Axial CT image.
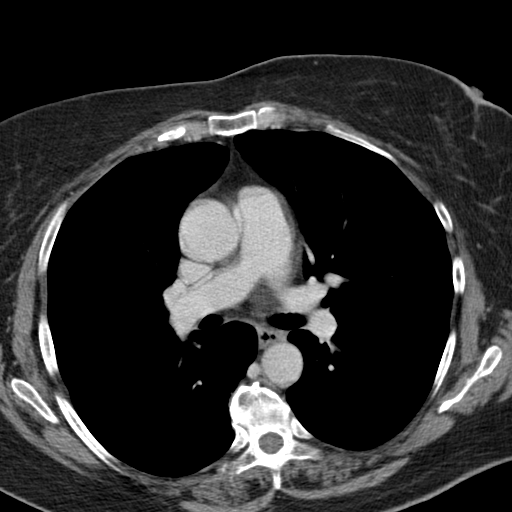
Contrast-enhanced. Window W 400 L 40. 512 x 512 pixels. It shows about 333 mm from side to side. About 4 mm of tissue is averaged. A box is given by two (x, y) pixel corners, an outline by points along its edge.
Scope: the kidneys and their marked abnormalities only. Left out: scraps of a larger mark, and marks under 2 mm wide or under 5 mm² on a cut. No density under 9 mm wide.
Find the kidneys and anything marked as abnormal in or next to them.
No kidney is on this slice, which lies roughly 14 cm above the level of the kidneys.